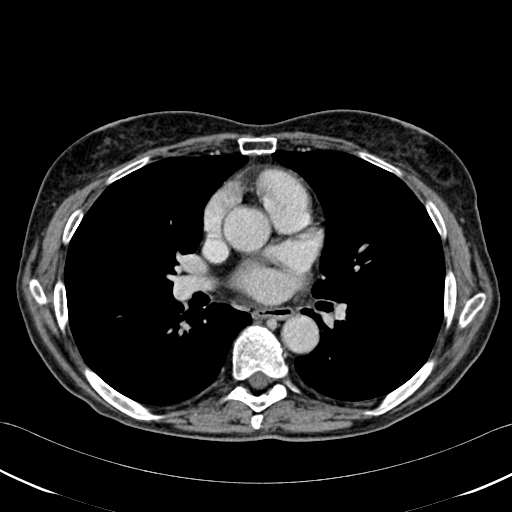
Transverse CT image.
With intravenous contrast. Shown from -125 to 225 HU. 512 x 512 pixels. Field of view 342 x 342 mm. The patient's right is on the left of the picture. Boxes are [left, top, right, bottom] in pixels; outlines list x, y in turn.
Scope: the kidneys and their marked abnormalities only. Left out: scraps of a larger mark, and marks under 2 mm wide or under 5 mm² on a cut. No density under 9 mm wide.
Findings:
The slice lies above the level of the kidneys, by roughly 14 cm; no kidney tissue is cut.